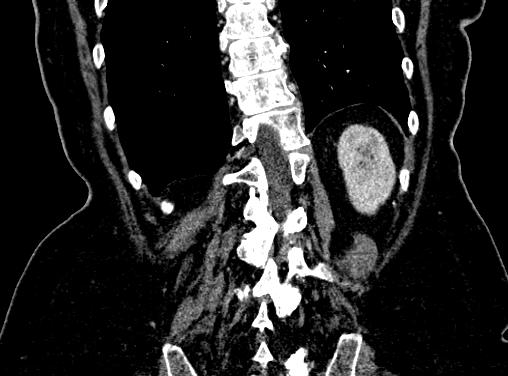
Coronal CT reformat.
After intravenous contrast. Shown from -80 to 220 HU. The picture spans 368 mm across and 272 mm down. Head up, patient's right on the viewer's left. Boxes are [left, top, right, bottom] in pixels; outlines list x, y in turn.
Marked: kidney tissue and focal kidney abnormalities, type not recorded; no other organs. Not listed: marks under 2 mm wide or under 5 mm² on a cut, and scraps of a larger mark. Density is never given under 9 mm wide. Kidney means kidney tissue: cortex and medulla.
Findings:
The right kidney is not seen on this cut. Left kidney tissue: outline [352, 126, 369, 126, 376, 129, 383, 135, 388, 145, 395, 172, 397, 174, 397, 182, 393, 187, 392, 194, 378, 211, 375, 211, 371, 214, 358, 213, 350, 203, 350, 197, 348, 195, 346, 181, 342, 170, 339, 166, 339, 142, 342, 134].
No focal abnormality is marked in the left kidney on this image.